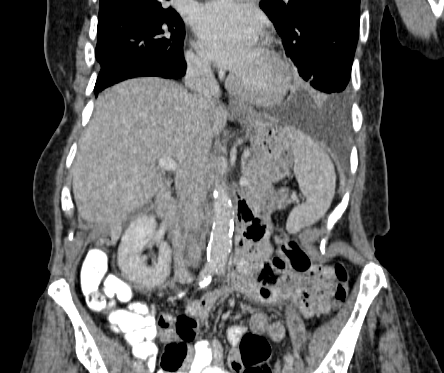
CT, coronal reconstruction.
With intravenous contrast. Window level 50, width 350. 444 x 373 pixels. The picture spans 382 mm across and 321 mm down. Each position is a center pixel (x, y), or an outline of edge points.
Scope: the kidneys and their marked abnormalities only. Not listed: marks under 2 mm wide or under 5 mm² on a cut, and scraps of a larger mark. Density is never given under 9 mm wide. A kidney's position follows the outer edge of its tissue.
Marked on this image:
Right kidney tissue: outline (145, 215) (155, 216) (157, 239) (154, 242) (154, 240) (153, 239) (142, 253) (145, 265) (153, 266) (157, 263) (157, 257) (159, 253) (158, 244) (168, 244) (171, 252) (168, 277) (160, 286) (153, 289) (140, 289) (136, 286) (133, 286) (133, 282) (126, 277) (119, 268) (117, 262) (118, 246) (121, 242) (123, 233) (138, 216). No left kidney on this image.
The right kidney shows no marked abnormality here.